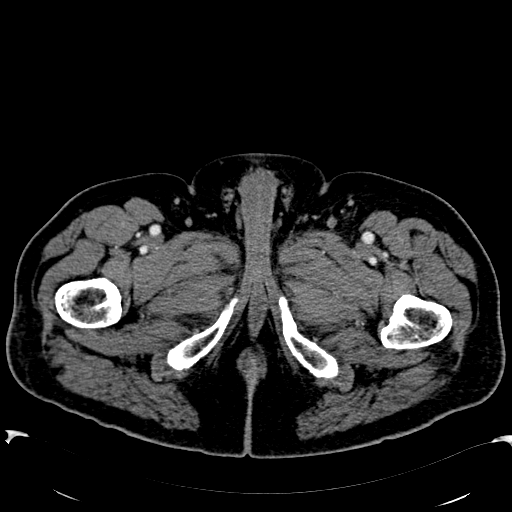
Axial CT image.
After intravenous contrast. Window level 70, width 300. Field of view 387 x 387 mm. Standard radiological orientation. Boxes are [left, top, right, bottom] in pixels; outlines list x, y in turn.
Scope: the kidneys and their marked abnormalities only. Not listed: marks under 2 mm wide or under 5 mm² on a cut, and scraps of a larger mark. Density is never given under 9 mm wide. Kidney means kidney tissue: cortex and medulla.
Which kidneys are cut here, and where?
No kidney is on this slice, which lies roughly 24 cm below the level of the kidneys.
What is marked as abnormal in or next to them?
None.